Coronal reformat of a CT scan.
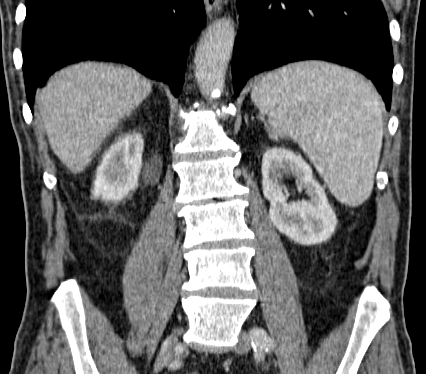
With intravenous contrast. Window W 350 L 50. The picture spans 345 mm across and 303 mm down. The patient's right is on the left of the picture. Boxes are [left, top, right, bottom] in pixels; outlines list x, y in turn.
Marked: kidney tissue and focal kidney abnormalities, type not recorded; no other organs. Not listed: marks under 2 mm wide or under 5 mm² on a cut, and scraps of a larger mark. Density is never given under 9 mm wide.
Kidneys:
The right renal parenchyma is at [89, 130, 145, 205]. Left kidney [260, 145, 338, 246].
[{"finding": "focal abnormality", "kidney": "right", "site": "medial part", "size": "26 by 16 mm", "density": "average density 15 HU, hypodense to the adjacent parenchyma (150 HU)", "location": "[141, 153, 164, 186]"}]